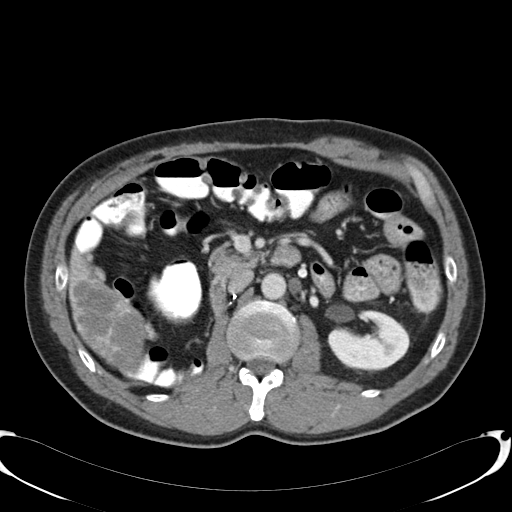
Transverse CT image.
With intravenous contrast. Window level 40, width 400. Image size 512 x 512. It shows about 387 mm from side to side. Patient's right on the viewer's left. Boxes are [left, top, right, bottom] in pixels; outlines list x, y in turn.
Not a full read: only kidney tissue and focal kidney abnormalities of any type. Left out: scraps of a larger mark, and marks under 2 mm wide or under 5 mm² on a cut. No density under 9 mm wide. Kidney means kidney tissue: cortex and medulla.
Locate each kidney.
There is no right kidney. Left kidney [326, 309, 411, 371].
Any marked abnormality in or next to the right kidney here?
No.
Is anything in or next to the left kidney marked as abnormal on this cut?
None to list on this cut.